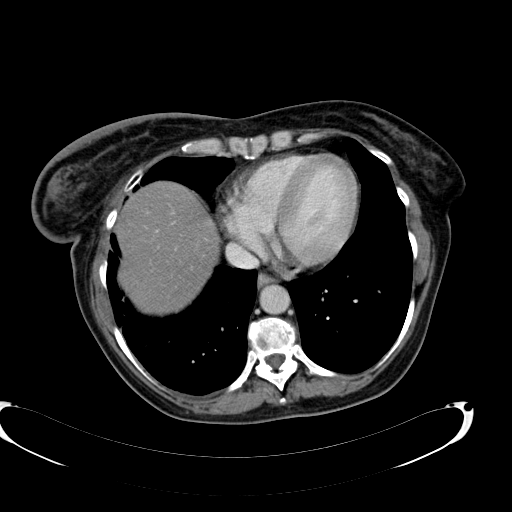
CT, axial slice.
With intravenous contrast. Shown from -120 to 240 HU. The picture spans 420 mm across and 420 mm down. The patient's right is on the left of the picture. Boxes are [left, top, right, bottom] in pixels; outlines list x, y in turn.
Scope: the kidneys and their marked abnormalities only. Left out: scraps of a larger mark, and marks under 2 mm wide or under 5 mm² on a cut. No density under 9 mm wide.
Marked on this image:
The slice lies above the level of the kidneys, by about 6 cm; no kidney tissue is cut.